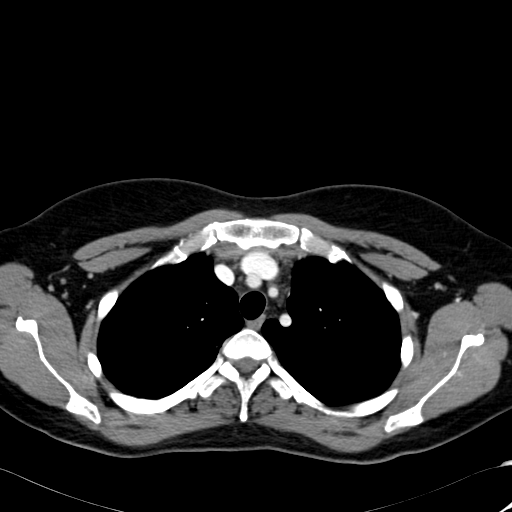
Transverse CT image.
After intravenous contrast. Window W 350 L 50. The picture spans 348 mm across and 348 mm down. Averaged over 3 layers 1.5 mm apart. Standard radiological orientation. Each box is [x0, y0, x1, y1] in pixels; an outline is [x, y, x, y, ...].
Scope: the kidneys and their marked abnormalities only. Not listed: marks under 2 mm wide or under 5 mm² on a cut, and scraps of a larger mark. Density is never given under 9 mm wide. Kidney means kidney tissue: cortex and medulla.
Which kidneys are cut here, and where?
This slice is about 21 cm above the level of the kidneys and shows no kidney.
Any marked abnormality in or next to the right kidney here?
No.
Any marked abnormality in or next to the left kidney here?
No.